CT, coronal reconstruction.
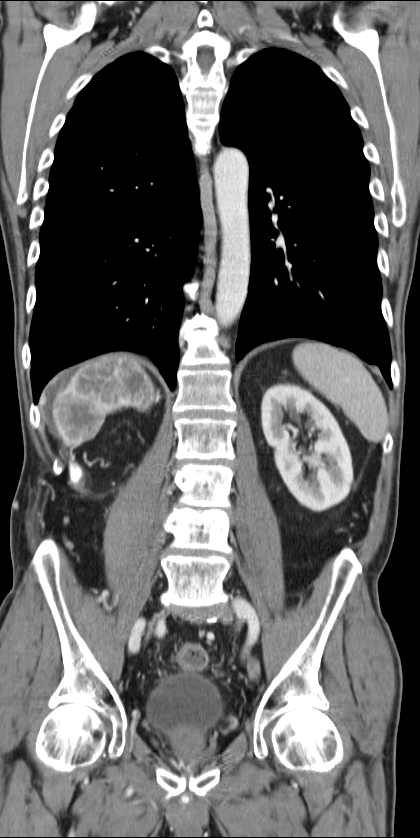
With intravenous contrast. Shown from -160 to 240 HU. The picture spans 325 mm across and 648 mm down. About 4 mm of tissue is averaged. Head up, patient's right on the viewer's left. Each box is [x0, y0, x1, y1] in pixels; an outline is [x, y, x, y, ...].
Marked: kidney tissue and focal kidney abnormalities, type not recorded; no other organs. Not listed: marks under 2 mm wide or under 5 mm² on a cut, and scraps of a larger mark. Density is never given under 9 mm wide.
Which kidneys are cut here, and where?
There is no right kidney. Left kidney tissue: outline [277, 384, 291, 384, 299, 386, 308, 390, 321, 401, 335, 418, 348, 444, 351, 453, 353, 468, 353, 480, 351, 489, 347, 497, 343, 501, 326, 510, 313, 511, 303, 506, 290, 492, 278, 470, 275, 461, 274, 450, 268, 444, 264, 436, 261, 419, 264, 394, 270, 387].
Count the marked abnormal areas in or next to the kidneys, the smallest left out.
None.
No focal abnormality is marked in the left kidney on this image.